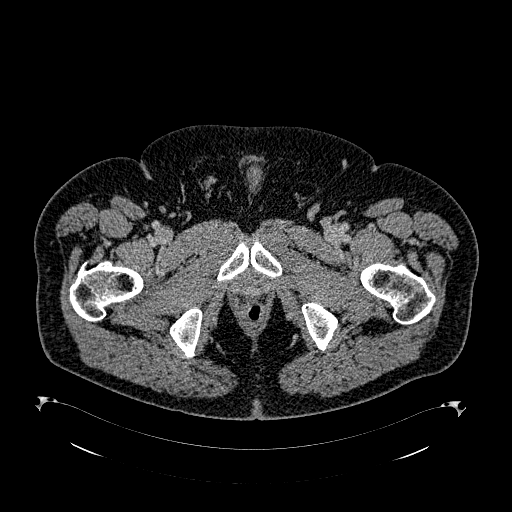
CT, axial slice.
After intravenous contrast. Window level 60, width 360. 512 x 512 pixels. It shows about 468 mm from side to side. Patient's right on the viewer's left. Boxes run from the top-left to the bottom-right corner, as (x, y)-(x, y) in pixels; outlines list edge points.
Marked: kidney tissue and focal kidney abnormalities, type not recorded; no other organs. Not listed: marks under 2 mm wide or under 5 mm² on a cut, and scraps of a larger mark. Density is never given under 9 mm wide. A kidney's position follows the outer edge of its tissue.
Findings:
This slice is roughly 25 cm below the level of the kidneys and shows no kidney.